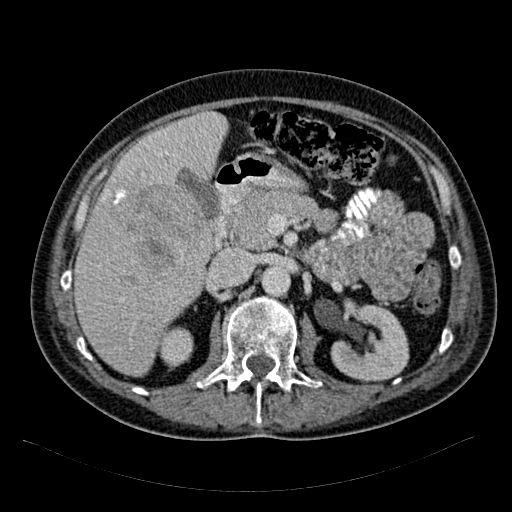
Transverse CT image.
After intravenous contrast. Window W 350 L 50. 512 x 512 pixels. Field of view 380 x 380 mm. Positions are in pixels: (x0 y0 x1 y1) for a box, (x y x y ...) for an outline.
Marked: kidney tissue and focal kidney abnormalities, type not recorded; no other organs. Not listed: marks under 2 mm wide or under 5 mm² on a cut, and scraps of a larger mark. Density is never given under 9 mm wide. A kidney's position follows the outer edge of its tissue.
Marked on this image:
The right renal parenchyma is at (160 328 194 368), at the level of its upper pole. The left renal parenchyma is at (330 304 411 382), cut through its interpolar region.
No focal abnormality is recorded in either kidney on this cut.